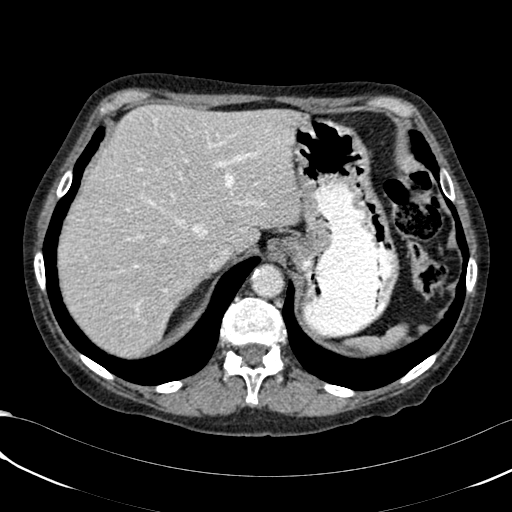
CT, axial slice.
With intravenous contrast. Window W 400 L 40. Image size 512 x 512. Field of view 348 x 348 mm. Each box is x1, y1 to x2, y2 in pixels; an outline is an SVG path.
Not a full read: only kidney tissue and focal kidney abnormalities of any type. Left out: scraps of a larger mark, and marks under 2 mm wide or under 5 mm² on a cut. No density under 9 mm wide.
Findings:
The slice lies above the level of the kidneys, by less than 3 cm; no kidney tissue is cut.